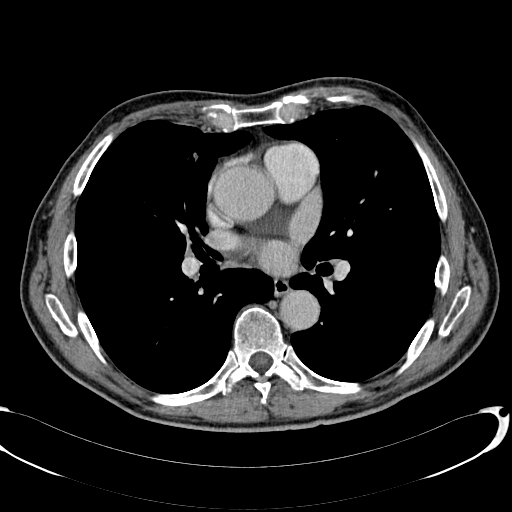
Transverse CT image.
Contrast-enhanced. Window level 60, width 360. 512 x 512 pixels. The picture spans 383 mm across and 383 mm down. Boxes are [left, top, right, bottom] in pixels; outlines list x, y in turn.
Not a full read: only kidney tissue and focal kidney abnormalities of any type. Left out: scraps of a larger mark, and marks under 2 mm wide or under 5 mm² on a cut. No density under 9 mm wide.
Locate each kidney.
The slice lies above the level of the kidneys, by about 15 cm; no kidney tissue is cut.
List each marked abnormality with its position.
None.